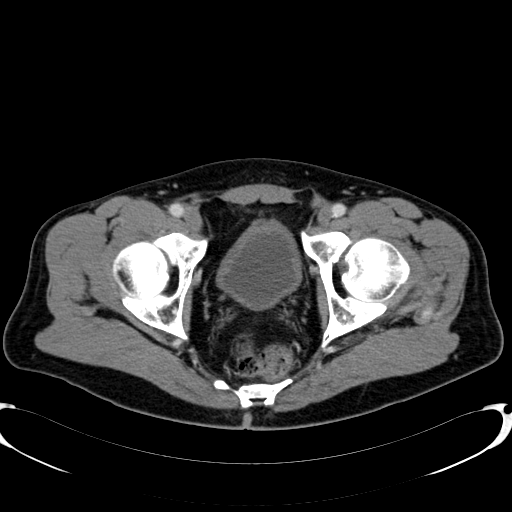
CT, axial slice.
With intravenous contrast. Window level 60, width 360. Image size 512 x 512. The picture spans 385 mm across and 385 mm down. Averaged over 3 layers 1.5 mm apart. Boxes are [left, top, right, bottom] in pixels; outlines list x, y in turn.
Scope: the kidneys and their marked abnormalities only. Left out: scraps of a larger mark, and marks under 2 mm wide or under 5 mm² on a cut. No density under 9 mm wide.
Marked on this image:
The slice lies below the level of the kidneys, by about 15 cm; no kidney tissue is cut.